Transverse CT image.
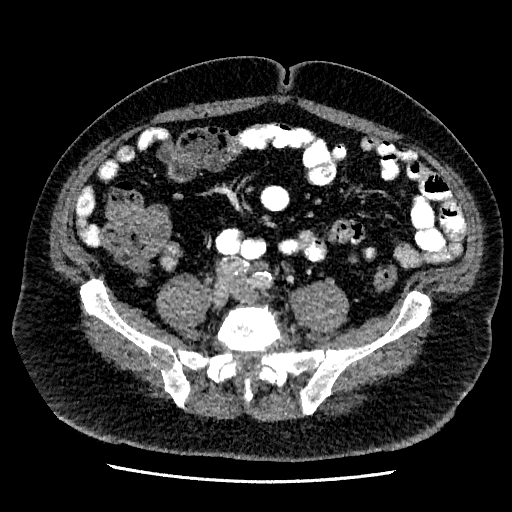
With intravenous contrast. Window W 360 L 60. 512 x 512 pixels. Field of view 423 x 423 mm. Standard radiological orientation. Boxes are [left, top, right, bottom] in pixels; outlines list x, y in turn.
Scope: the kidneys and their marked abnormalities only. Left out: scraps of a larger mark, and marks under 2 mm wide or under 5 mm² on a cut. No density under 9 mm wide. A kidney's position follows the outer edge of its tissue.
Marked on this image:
No kidney is on this slice, which lies less than 3 cm below the level of the kidneys.